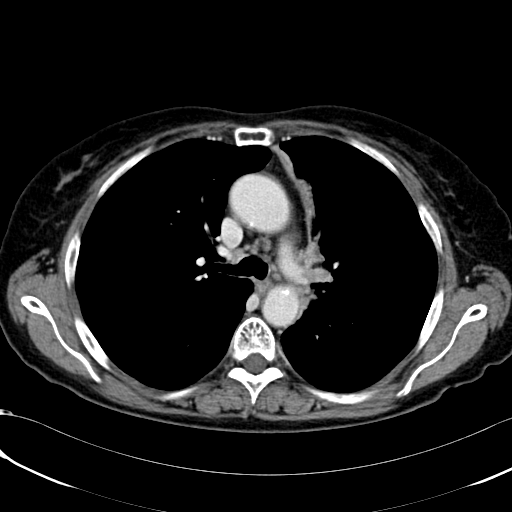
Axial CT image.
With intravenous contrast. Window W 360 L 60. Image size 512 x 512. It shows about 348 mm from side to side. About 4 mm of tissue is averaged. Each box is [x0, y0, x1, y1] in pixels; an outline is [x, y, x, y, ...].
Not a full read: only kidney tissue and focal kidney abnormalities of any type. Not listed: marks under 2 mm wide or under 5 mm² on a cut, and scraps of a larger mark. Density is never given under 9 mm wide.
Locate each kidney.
The slice lies above the level of the kidneys, by roughly 18 cm; no kidney tissue is cut.
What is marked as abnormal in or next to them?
None.